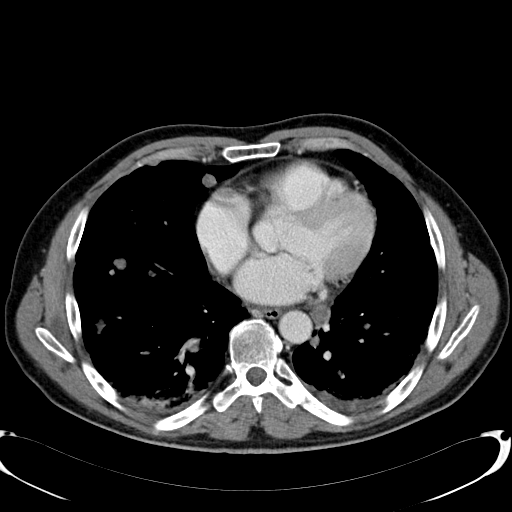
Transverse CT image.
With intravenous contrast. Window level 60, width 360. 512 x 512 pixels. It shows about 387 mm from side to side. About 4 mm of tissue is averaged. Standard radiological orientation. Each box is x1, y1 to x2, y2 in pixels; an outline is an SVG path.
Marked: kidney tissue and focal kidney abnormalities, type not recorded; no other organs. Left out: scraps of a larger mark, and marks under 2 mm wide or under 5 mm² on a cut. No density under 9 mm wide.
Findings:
This slice is about 9 cm above the level of the kidney and shows no kidney.